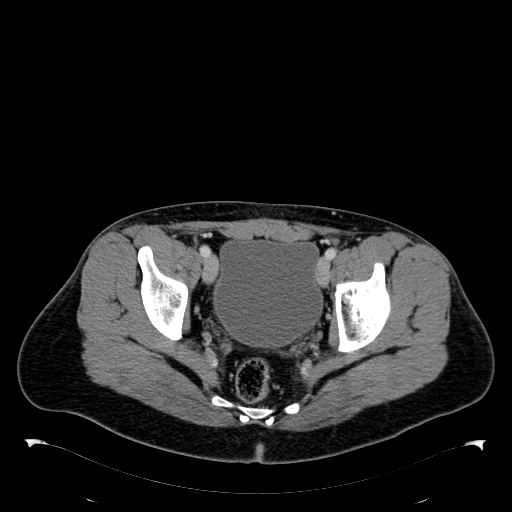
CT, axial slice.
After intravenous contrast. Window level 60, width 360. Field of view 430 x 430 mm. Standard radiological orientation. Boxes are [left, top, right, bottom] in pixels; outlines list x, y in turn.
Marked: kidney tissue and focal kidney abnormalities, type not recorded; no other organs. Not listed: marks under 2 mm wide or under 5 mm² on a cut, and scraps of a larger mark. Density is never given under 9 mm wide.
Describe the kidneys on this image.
The slice lies below the level of the kidneys, by roughly 17 cm; no kidney tissue is cut.